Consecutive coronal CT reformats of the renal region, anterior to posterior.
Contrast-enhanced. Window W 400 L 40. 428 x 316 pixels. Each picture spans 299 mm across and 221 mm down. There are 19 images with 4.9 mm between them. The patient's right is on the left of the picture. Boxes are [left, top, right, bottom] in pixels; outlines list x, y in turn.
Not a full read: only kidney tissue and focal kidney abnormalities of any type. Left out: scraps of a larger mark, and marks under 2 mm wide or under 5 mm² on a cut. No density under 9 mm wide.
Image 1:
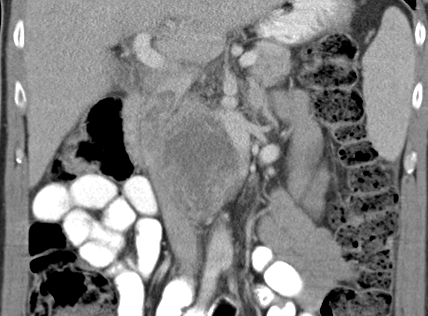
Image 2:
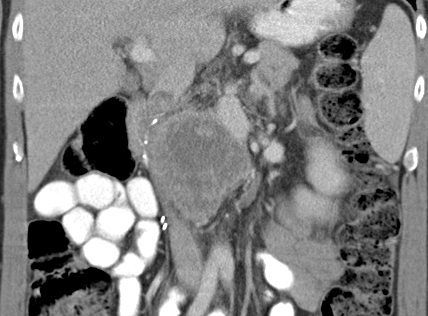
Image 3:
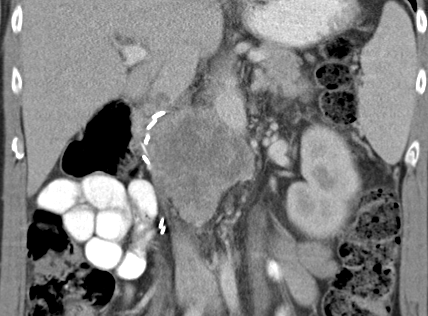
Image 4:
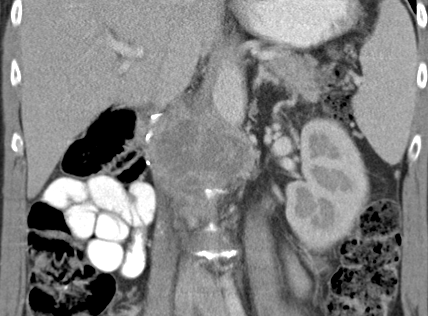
The left kidney comes into view on image 2. Image 3: left kidney [285, 123, 363, 241]. Images 1 to 4: no focal abnormality recorded.
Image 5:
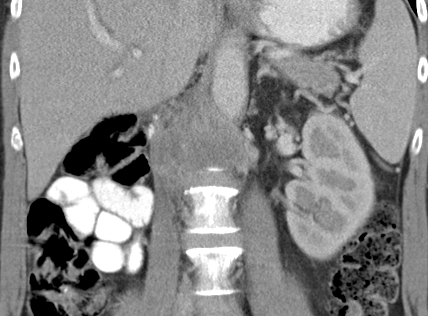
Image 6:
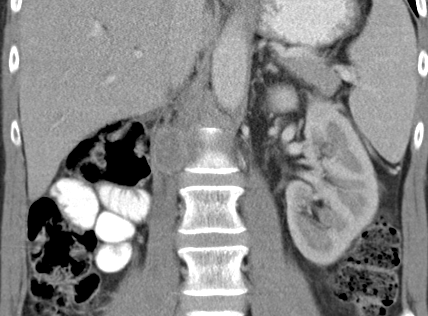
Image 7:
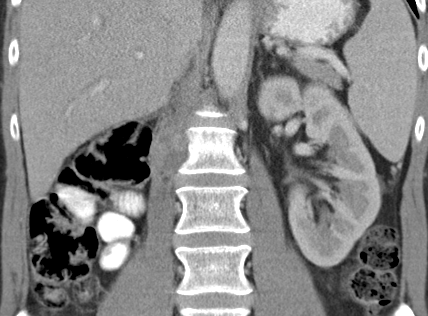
On image 7, left kidney [256, 75, 383, 271]. Images 5 to 7: no focal abnormality recorded.
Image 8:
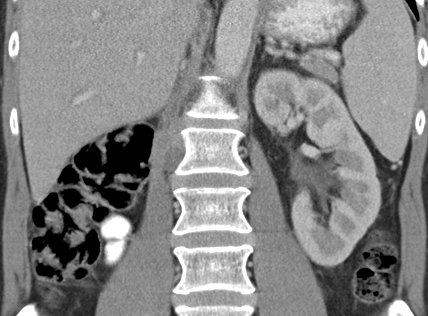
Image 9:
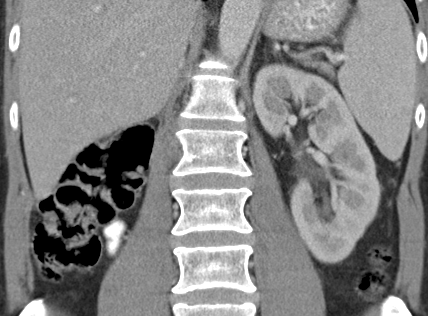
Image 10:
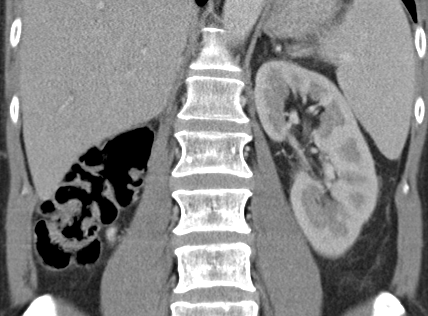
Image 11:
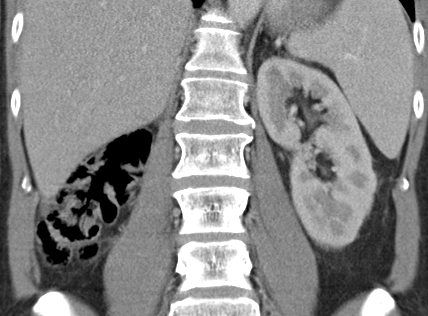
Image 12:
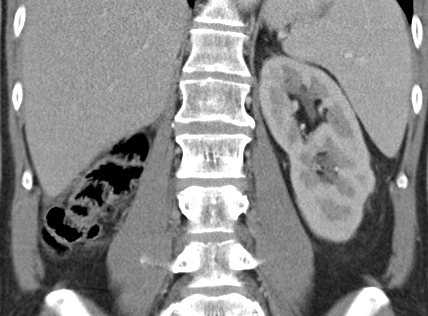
Image 11: left kidney [255, 55, 379, 251]. Images 8 to 12: no focal abnormality recorded.
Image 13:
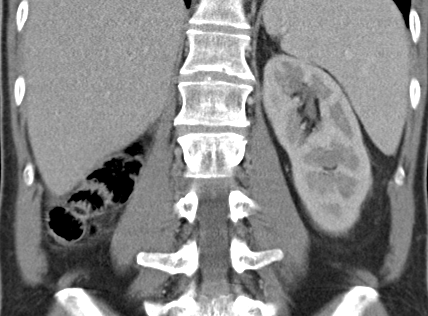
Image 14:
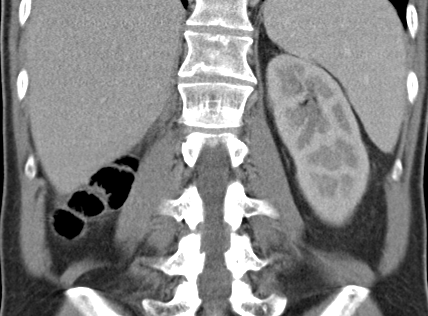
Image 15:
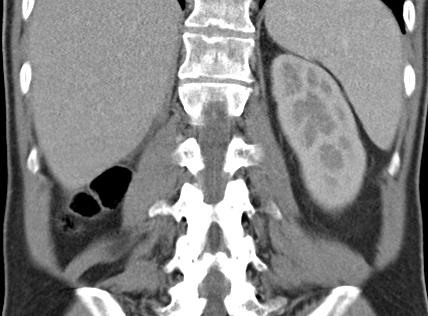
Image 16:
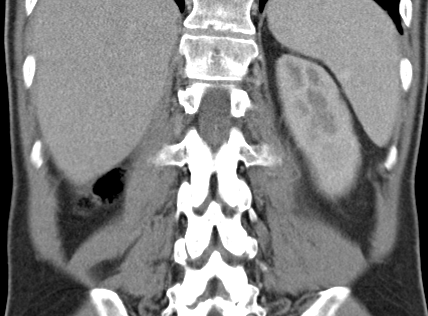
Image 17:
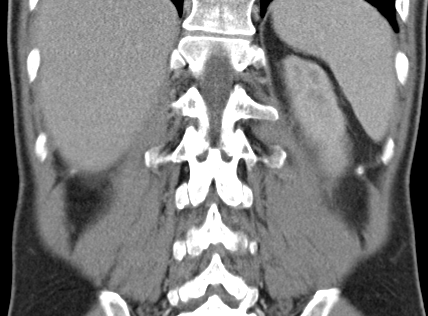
On image 15, left kidney [269, 52, 369, 213]. No focal abnormality is marked on images 13 to 17.
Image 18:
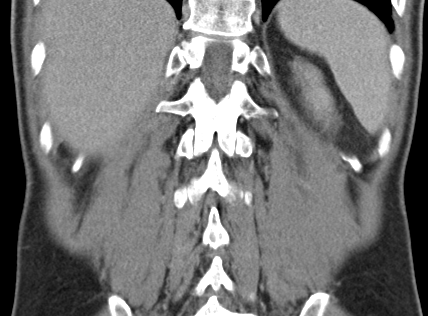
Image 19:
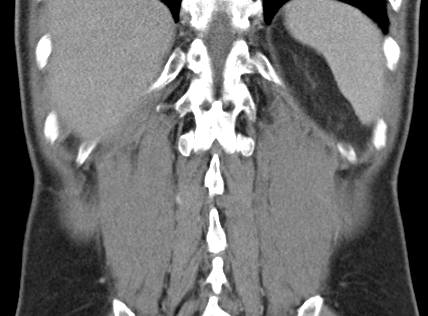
Images 18 to 19: no focal abnormality recorded. The left kidney ends on image 18.
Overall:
The right kidney is absent.
Left kidney: about 16 cm long, about 360 mL of kidney tissue, no marked focal abnormalities.